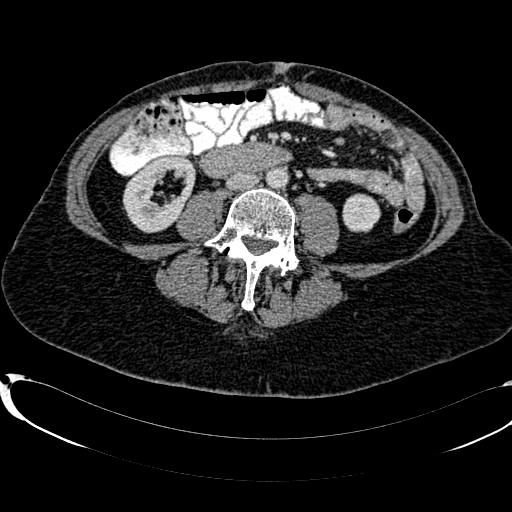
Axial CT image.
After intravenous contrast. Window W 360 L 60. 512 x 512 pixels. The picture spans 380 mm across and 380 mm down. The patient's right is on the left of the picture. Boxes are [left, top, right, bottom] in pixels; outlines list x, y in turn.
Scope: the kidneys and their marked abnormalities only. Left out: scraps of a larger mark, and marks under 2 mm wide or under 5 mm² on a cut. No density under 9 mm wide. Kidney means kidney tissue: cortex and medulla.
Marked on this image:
Right kidney [122, 155, 197, 235]. The left renal parenchyma is at [340, 192, 382, 234], cut through its lower pole.
No focal abnormality is marked in either kidney on this image.